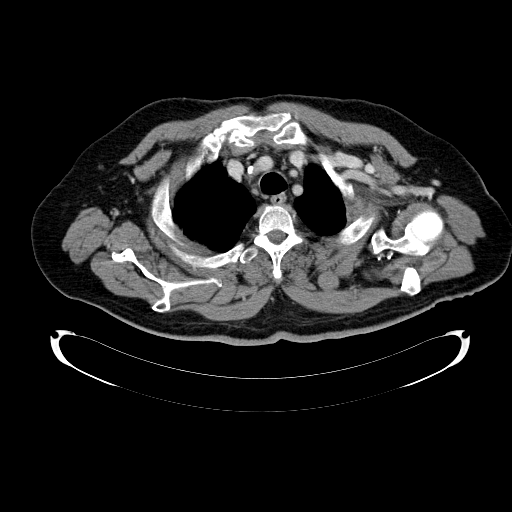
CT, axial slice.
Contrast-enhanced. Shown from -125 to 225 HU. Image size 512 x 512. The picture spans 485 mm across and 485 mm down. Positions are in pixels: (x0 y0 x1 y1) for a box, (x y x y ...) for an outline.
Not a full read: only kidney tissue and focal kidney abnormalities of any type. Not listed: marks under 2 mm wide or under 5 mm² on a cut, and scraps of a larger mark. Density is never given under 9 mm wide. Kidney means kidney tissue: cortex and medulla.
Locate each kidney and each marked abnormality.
The slice lies above the level of the kidneys, by about 24 cm; no kidney tissue is cut.